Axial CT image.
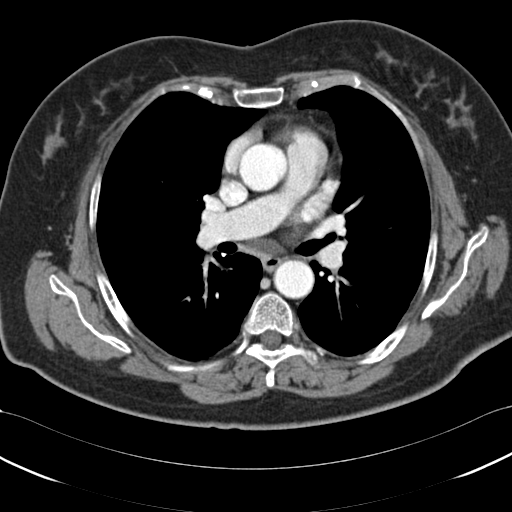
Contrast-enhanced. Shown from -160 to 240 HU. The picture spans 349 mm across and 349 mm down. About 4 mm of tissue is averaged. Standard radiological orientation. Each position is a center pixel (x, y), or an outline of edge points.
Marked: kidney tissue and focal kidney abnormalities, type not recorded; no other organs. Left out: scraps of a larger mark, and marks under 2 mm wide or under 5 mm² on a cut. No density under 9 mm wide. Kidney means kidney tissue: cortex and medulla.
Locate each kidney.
The slice lies above the level of the kidneys, by about 11 cm; no kidney tissue is cut.
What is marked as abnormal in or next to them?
None.